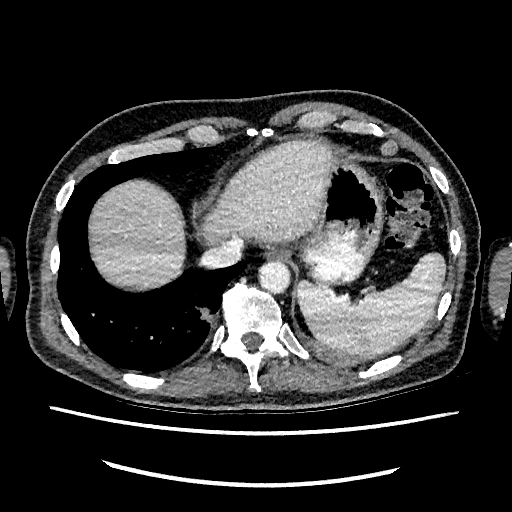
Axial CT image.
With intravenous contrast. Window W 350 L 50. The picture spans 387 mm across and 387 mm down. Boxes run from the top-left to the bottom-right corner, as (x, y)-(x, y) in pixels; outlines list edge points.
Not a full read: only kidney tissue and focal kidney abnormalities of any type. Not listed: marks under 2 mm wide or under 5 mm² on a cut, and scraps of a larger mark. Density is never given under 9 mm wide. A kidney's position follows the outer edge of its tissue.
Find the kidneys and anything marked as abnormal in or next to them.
The slice lies above the level of the kidney, by about 4 cm; no kidney tissue is cut.